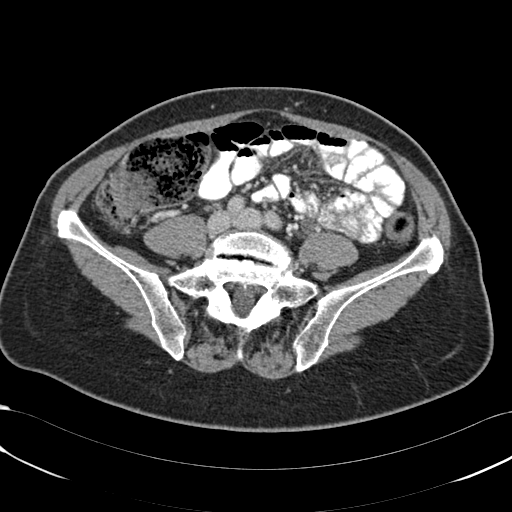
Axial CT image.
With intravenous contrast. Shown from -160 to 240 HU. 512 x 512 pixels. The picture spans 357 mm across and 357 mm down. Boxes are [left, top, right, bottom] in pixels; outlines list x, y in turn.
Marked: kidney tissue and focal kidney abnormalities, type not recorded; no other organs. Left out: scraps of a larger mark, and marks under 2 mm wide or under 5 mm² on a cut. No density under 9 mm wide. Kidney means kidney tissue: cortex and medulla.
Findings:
No kidney is on this slice, which lies less than 3 cm below the level of the kidneys.